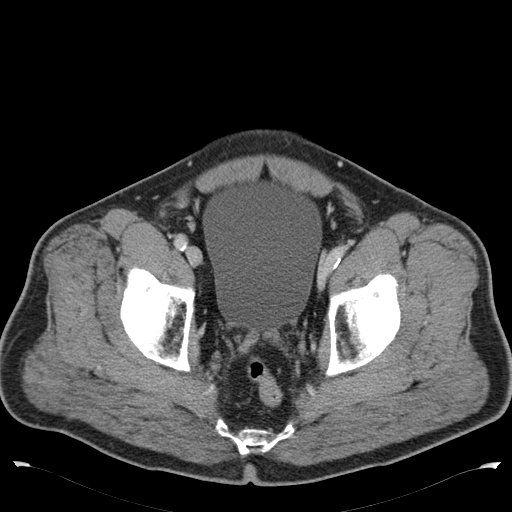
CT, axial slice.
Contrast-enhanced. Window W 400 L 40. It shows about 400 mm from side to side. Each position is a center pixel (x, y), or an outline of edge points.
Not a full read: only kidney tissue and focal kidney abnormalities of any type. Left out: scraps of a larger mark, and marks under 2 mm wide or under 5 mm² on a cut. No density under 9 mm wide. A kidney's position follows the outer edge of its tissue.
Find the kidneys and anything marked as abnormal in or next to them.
The slice lies below the level of the kidneys, by about 15 cm; no kidney tissue is cut.